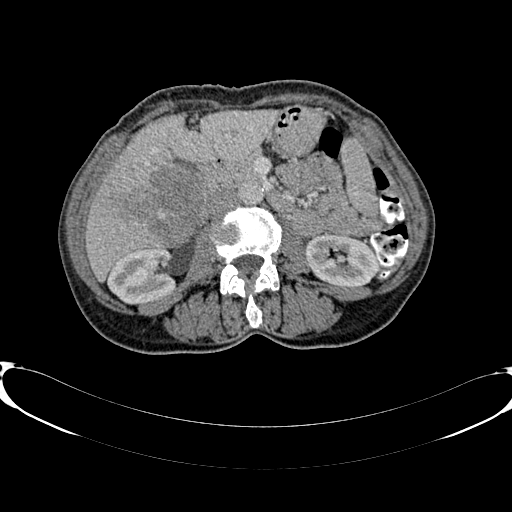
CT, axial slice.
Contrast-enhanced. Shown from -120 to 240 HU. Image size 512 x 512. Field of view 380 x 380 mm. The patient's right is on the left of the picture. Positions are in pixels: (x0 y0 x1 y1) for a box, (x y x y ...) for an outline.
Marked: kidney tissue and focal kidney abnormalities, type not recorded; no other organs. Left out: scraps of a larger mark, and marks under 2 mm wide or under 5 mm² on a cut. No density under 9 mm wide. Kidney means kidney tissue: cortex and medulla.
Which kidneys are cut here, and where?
Right kidney tissue: (105 247 177 307). The left renal parenchyma is at (304 233 380 289).
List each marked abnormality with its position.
No focal lesion is recorded in either kidney on this cut.